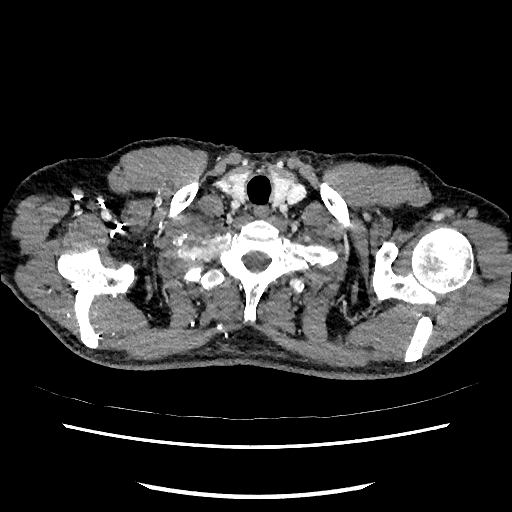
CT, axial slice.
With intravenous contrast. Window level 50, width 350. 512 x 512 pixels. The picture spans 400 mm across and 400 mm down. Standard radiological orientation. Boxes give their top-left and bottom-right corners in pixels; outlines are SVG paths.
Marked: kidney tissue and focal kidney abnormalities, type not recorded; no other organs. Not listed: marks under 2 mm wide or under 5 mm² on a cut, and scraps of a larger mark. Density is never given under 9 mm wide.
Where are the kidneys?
This slice is roughly 25 cm above the level of the kidneys and shows no kidney.
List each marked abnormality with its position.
None.